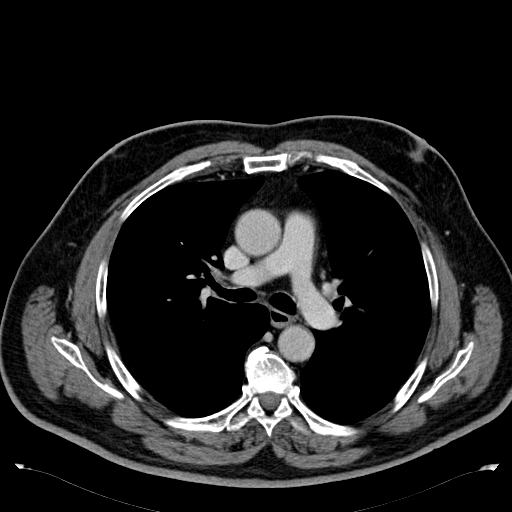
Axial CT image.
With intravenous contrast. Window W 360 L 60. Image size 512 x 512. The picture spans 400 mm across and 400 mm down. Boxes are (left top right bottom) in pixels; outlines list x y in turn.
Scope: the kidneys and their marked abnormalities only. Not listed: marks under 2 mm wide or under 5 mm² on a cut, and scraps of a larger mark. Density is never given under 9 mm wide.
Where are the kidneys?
The slice lies above the level of the kidneys, by about 16 cm; no kidney tissue is cut.
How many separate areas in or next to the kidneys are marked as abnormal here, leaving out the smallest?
None.